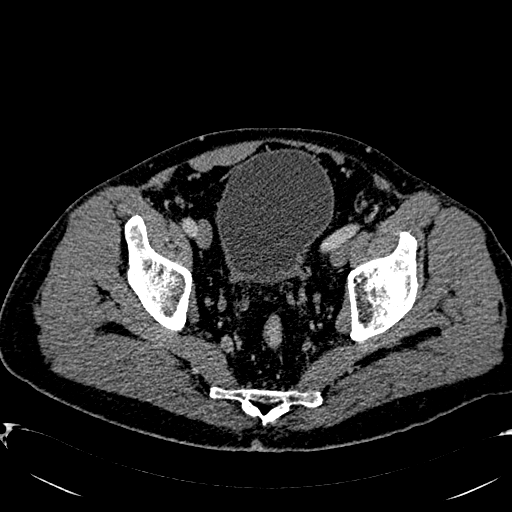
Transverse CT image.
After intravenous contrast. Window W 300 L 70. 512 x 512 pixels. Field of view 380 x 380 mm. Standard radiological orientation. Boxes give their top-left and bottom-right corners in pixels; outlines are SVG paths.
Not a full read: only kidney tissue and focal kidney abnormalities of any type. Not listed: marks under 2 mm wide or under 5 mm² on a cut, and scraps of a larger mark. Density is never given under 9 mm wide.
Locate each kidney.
This slice is about 15 cm below the level of the kidney and shows no kidney.
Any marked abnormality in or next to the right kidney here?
No.
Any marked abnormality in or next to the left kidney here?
No.